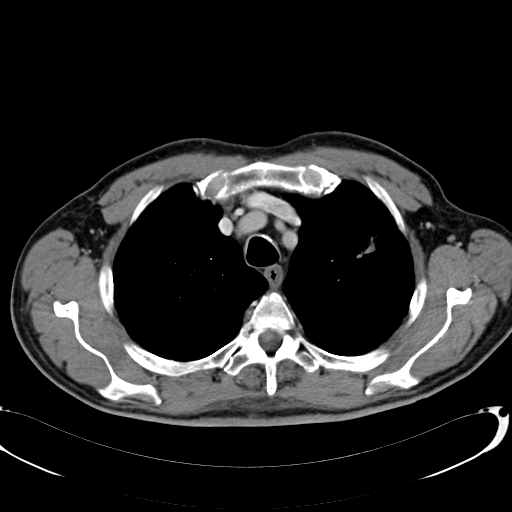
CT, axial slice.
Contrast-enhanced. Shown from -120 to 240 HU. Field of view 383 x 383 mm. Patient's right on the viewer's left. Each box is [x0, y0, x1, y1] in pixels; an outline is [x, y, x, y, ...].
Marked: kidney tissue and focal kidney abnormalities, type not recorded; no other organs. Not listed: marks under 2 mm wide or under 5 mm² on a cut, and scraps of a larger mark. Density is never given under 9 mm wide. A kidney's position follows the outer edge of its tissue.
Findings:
No kidney is on this slice, which lies about 25 cm above the level of the kidneys.